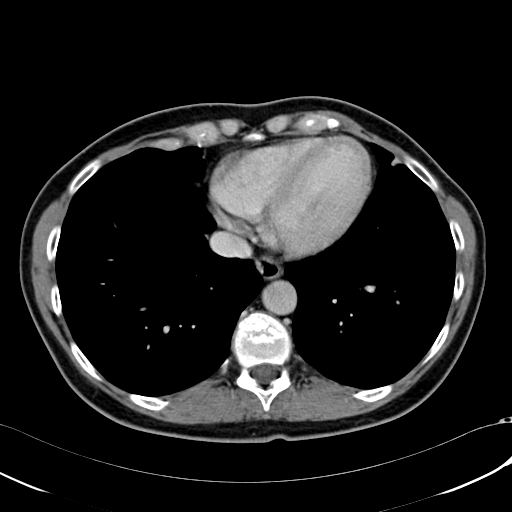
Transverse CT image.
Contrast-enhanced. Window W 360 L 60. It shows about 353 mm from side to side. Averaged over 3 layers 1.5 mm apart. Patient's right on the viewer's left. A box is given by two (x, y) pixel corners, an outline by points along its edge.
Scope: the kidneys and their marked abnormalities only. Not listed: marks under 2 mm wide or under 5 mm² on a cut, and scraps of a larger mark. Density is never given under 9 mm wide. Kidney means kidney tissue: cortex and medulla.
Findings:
No kidney is on this slice, which lies roughly 6 cm above the level of the kidneys.